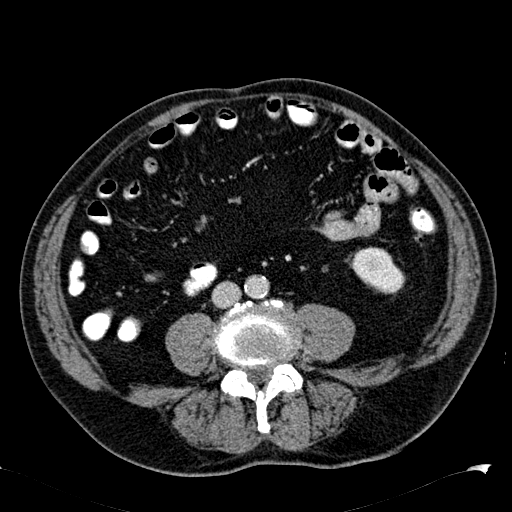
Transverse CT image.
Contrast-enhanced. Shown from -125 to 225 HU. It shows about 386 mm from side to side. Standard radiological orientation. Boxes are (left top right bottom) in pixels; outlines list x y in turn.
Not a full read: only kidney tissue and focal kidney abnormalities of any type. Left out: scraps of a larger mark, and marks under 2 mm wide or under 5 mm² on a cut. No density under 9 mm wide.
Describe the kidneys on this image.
No right kidney on this image. Left kidney tissue: (350 246 408 295); the slice crosses its lower pole.
The left kidney shows no marked lesion here.